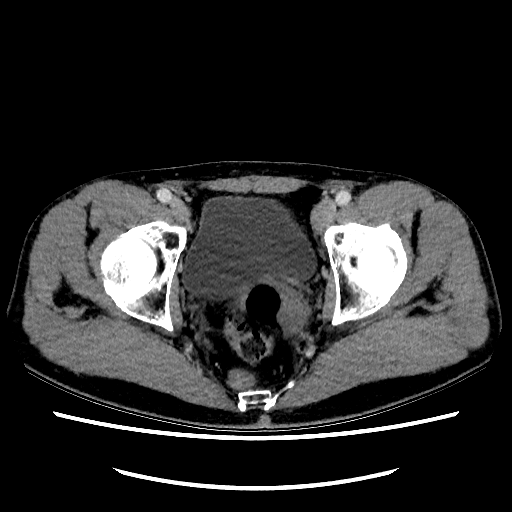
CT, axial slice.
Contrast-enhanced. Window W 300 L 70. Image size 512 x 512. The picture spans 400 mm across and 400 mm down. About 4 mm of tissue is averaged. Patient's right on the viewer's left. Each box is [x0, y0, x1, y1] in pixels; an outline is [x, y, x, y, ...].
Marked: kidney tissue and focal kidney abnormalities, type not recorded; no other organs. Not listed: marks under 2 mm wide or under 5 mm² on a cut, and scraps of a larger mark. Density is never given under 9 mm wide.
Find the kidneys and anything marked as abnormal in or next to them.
The slice lies below the level of the kidneys, by roughly 18 cm; no kidney tissue is cut.